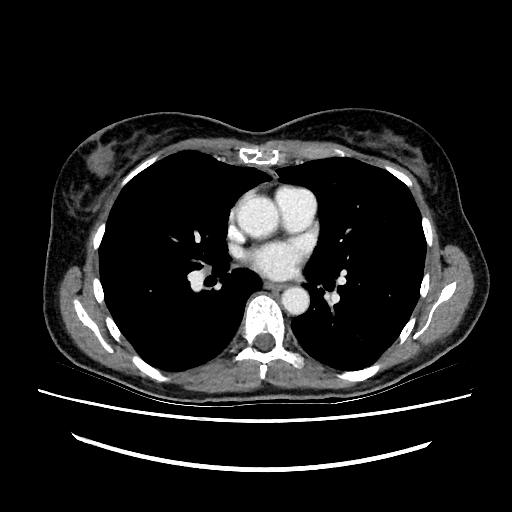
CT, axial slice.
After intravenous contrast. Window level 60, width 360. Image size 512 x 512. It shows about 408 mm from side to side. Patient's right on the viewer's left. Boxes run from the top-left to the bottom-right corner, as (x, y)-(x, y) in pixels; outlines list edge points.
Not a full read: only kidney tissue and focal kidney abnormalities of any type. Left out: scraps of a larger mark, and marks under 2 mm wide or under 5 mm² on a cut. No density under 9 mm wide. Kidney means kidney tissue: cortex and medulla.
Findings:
This slice is about 12 cm above the level of the kidneys and shows no kidney.